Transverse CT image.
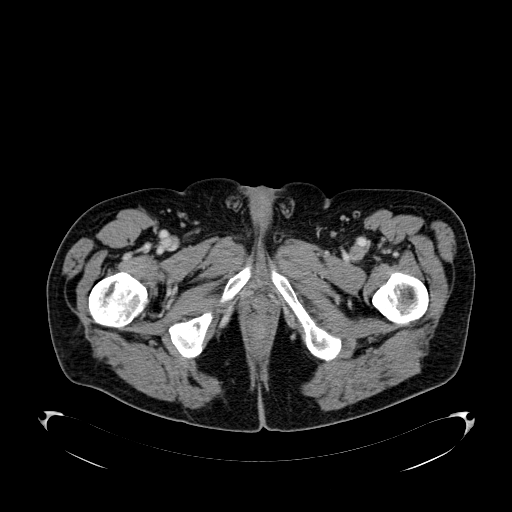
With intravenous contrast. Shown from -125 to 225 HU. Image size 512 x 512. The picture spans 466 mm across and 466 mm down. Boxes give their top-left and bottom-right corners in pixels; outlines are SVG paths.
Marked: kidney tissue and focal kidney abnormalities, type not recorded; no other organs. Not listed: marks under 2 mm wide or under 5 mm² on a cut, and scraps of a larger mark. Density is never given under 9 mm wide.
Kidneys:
The slice lies below the level of the kidneys, by roughly 26 cm; no kidney tissue is cut.